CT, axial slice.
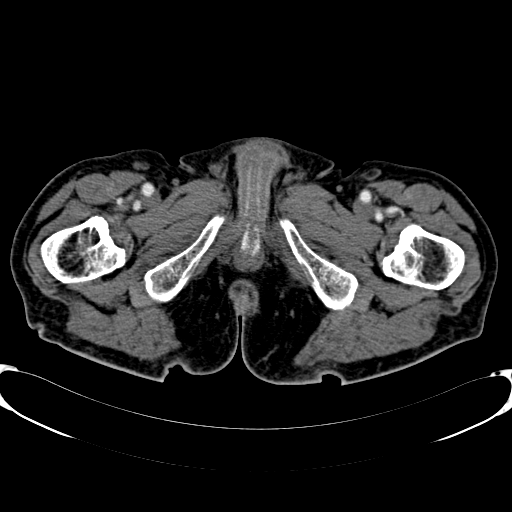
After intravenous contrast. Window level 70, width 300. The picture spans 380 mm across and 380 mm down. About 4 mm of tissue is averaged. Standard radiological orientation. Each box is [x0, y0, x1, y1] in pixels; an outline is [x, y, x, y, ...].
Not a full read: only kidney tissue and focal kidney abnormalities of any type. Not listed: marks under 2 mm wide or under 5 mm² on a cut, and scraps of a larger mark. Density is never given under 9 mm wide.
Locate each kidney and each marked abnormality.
No kidney is on this slice, which lies roughly 26 cm below the level of the kidneys.